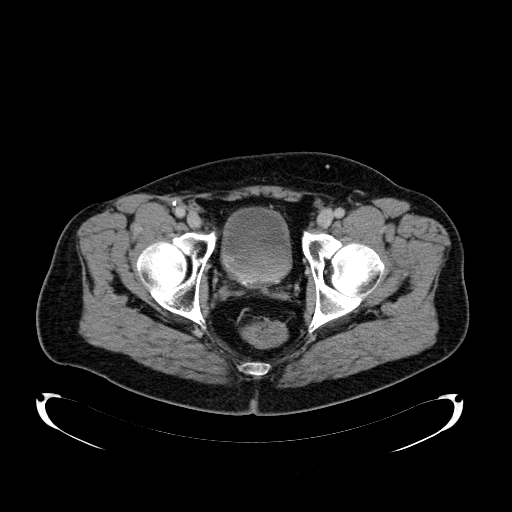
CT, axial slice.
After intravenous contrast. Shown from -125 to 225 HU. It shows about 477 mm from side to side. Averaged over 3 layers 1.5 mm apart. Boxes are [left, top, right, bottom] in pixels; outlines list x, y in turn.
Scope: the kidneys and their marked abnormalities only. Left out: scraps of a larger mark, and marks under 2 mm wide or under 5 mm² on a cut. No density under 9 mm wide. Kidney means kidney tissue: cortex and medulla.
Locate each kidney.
The slice lies below the level of the kidneys, by about 19 cm; no kidney tissue is cut.
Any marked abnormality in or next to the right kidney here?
No.
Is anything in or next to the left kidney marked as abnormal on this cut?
No.